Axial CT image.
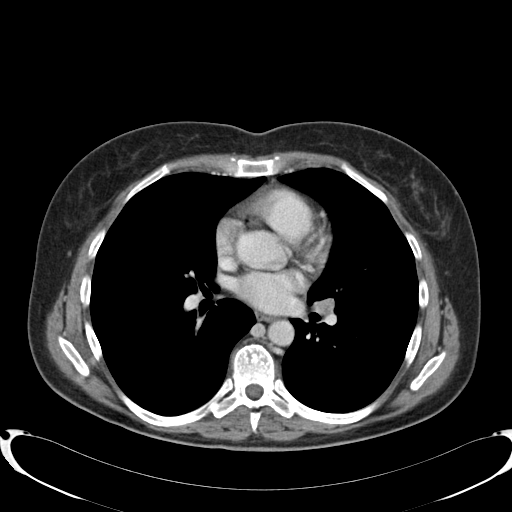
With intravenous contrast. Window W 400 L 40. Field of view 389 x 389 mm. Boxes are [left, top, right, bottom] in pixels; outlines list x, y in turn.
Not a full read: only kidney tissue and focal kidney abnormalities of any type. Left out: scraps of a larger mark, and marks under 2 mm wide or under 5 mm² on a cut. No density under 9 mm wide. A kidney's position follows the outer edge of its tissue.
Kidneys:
This slice is roughly 11 cm above the level of the kidneys and shows no kidney.